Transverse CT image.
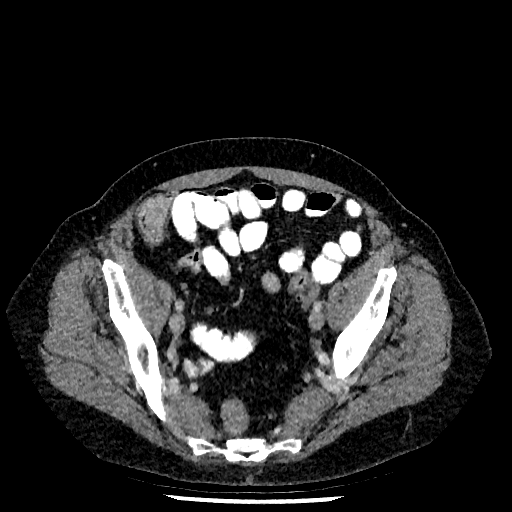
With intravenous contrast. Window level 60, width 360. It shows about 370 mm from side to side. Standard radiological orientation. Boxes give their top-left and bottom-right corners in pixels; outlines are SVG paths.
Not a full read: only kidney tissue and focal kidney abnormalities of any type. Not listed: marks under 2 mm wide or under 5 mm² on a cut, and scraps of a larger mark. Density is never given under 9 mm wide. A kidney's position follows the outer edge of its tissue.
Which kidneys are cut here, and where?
The slice lies below the level of the kidneys, by about 9 cm; no kidney tissue is cut.
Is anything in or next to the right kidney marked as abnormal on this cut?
No.
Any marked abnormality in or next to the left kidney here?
No.